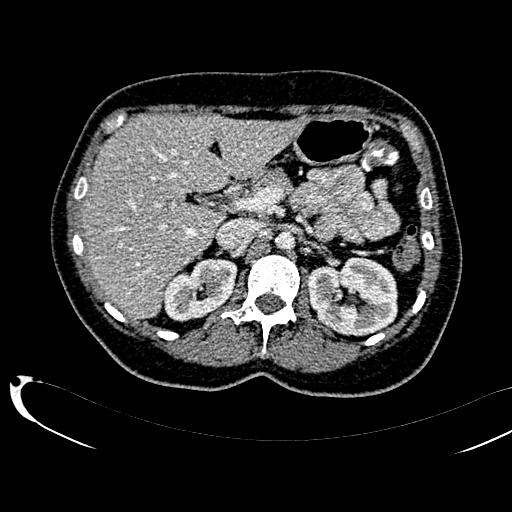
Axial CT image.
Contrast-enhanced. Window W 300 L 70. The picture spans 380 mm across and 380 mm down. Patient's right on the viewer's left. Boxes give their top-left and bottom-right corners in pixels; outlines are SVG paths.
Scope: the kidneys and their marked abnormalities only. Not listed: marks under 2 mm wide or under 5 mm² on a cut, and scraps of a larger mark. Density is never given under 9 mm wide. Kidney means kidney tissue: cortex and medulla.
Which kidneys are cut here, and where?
Right kidney tissue: outline M207 260H226L233 262L237 265L235 284L231 295L222 304L218 305L204 317H194L183 321H177L171 318L168 315L165 306V294L169 282L176 278L178 275L192 274L194 271V267L197 264H200Z, at the level of its upper pole. Left kidney tissue: outline M349 259H362L378 263L384 269L392 274L397 285V313L394 321L386 325L382 329H379L369 335L354 336L336 332L334 329L324 324L318 318V310L312 308L309 293V276L312 271L322 267H329L340 273Z.
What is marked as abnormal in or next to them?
No focal abnormality is recorded in either kidney on this cut.